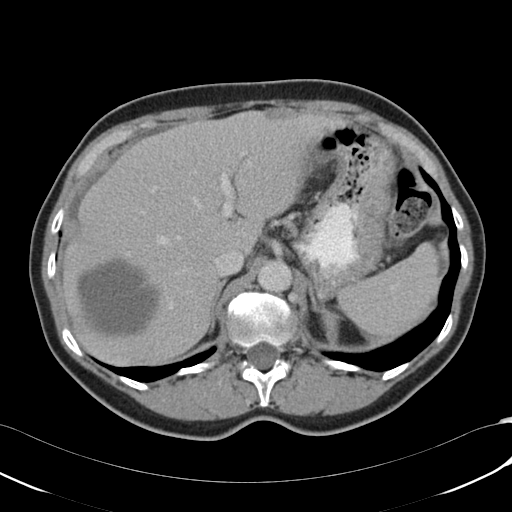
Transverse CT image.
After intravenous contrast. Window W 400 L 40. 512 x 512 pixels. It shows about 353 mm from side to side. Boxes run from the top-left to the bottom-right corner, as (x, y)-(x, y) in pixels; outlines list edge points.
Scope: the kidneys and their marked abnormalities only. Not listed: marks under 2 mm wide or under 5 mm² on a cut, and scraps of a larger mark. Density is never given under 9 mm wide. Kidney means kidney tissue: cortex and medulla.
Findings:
No right kidney on this image. The left renal parenchyma is at (321, 313)-(338, 334).
Lesion of the left kidney, 6 by 6 mm, at (326, 331)-(337, 342).